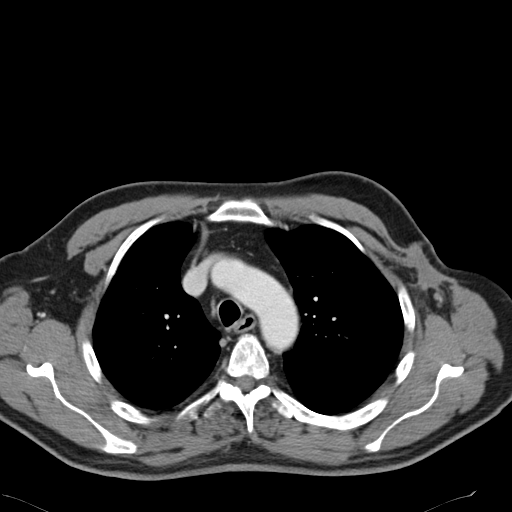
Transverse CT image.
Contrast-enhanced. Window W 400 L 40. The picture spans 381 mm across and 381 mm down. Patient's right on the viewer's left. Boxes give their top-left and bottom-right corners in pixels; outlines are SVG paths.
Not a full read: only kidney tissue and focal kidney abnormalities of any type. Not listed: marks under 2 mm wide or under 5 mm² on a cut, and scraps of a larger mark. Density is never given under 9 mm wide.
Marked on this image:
This slice is roughly 20 cm above the level of the kidneys and shows no kidney.